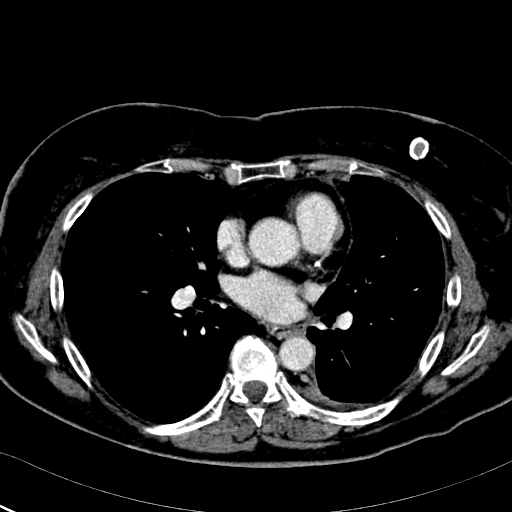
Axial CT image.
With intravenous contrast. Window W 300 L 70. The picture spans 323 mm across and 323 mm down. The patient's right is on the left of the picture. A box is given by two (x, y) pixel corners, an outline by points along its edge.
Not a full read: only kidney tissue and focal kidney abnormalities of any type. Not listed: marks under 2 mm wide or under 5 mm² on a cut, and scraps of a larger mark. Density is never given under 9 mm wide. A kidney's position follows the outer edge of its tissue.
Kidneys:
This slice is roughly 13 cm above the level of the kidneys and shows no kidney.